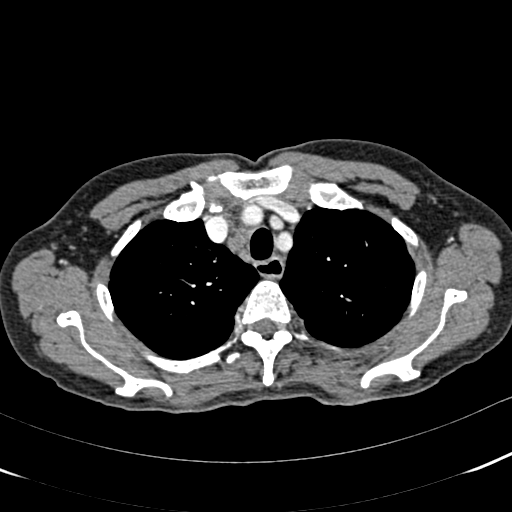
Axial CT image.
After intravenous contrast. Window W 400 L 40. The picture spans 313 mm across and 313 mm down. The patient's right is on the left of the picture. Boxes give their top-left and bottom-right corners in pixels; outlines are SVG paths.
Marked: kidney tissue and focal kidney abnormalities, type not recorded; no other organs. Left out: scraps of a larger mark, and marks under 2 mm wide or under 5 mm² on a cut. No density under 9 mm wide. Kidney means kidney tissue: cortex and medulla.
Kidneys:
This slice is roughly 19 cm above the level of the kidneys and shows no kidney.